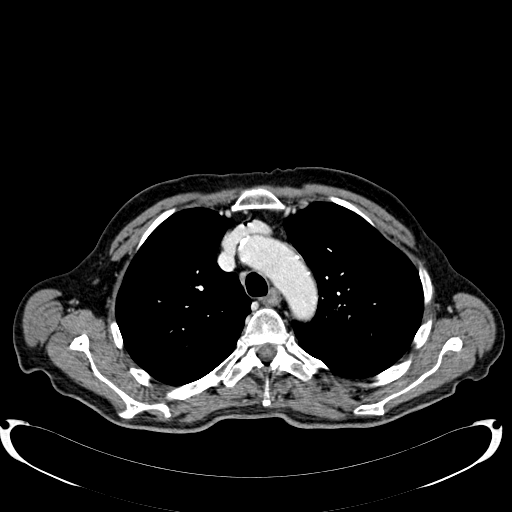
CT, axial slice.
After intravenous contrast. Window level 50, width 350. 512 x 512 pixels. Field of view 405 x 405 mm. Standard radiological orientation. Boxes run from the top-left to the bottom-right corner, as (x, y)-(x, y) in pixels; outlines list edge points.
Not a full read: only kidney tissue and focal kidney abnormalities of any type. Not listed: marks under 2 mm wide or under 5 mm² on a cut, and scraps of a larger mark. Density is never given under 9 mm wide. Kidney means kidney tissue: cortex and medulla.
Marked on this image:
No kidney is on this slice, which lies about 22 cm above the level of the kidney.